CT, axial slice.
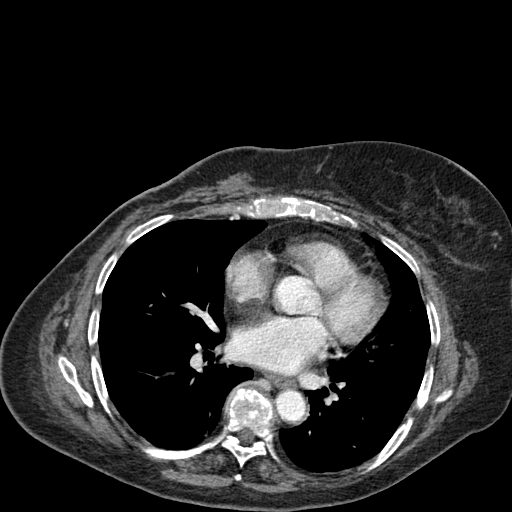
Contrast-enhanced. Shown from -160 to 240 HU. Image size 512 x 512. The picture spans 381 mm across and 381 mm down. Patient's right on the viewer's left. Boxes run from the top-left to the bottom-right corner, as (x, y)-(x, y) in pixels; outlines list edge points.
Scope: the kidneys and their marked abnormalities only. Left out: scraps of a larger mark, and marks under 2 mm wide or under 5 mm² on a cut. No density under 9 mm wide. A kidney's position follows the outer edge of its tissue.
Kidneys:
No kidney is on this slice, which lies about 9 cm above the level of the kidneys.